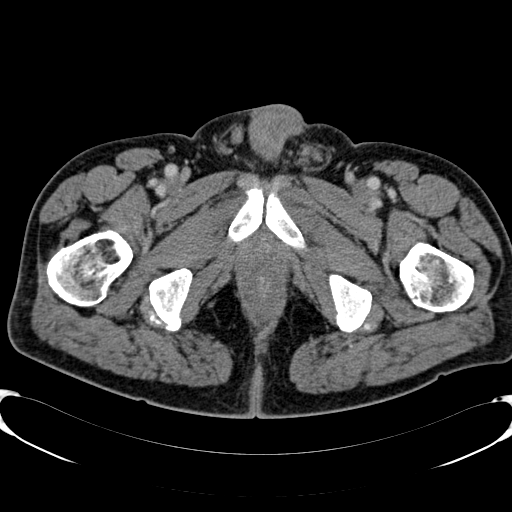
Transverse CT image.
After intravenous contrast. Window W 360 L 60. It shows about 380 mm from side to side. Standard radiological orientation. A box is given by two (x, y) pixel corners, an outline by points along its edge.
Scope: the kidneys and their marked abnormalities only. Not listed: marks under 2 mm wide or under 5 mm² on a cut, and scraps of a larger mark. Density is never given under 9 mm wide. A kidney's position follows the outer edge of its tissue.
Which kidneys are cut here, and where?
The slice lies below the level of the kidneys, by about 21 cm; no kidney tissue is cut.
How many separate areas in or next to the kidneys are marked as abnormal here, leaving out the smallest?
None.